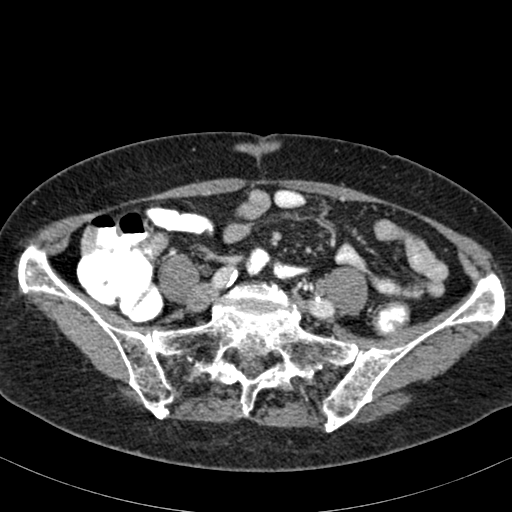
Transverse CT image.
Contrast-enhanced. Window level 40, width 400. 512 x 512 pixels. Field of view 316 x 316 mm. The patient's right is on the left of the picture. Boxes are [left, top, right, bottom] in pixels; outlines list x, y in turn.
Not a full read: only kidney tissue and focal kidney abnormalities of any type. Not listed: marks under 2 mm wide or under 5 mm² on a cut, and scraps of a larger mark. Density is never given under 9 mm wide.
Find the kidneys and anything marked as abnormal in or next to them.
No kidney is on this slice, which lies about 7 cm below the level of the kidneys.